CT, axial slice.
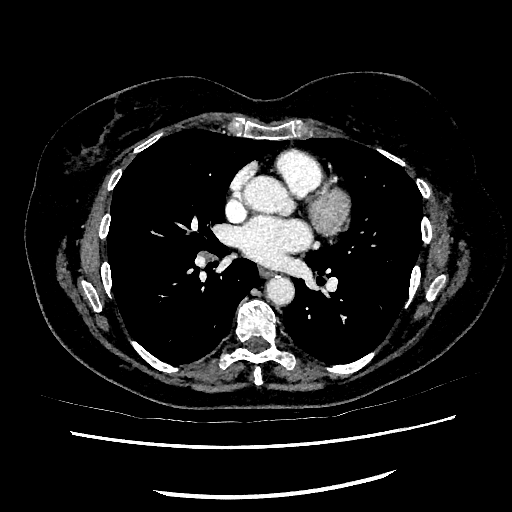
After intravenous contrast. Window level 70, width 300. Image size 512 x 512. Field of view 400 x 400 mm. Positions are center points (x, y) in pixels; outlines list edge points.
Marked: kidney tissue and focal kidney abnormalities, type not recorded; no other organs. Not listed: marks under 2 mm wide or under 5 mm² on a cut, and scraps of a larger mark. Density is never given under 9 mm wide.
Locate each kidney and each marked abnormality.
The slice lies above the level of the kidneys, by roughly 10 cm; no kidney tissue is cut.